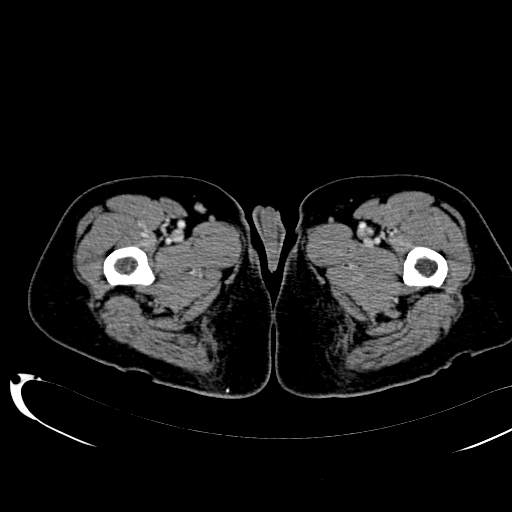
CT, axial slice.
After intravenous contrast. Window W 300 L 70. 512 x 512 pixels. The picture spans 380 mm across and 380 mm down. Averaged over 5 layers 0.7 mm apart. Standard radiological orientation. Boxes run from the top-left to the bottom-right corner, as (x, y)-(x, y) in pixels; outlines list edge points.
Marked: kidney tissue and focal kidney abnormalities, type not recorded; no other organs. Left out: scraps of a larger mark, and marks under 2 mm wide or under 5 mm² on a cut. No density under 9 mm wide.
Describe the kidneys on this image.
The slice lies below the level of the kidneys, by about 24 cm; no kidney tissue is cut.